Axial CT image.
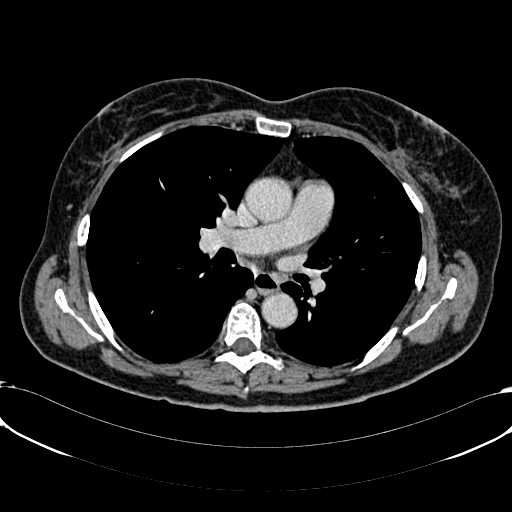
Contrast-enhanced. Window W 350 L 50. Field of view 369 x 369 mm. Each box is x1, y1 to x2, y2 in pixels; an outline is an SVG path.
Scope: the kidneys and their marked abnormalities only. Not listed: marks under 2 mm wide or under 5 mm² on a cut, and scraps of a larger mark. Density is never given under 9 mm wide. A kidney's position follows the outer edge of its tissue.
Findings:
This slice is about 13 cm above the level of the kidneys and shows no kidney.